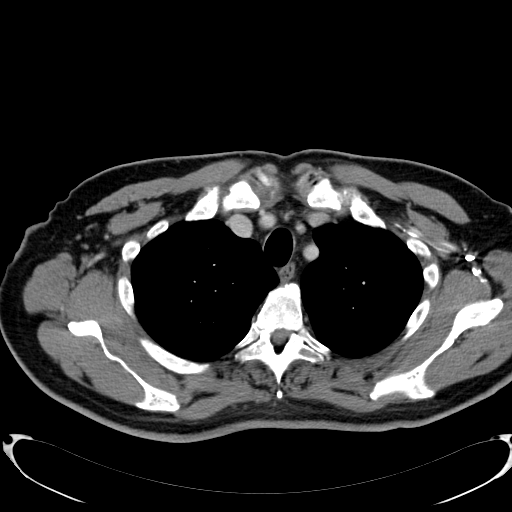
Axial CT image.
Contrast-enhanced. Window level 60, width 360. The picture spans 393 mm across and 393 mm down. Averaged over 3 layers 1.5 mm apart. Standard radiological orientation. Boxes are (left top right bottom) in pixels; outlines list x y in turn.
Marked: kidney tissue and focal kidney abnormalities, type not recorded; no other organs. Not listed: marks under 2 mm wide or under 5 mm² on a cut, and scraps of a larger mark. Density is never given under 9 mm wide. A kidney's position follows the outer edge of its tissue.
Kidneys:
This slice is about 25 cm above the level of the kidneys and shows no kidney.